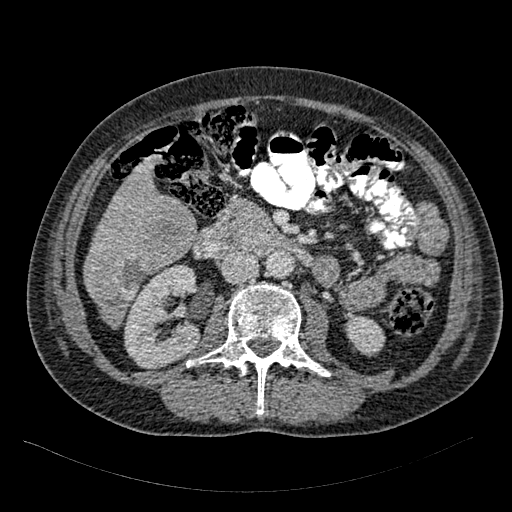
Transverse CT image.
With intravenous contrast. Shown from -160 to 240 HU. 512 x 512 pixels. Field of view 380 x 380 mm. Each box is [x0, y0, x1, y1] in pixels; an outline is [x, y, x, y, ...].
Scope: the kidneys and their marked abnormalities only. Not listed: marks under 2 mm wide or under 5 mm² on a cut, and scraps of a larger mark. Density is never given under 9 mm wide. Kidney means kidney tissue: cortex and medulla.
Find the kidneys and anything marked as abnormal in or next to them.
Right kidney [123, 264, 201, 371], cut through its interpolar region. Left kidney tissue: [346, 316, 388, 357], cut through its lower pole.
No focal abnormality is marked in either kidney on this image.